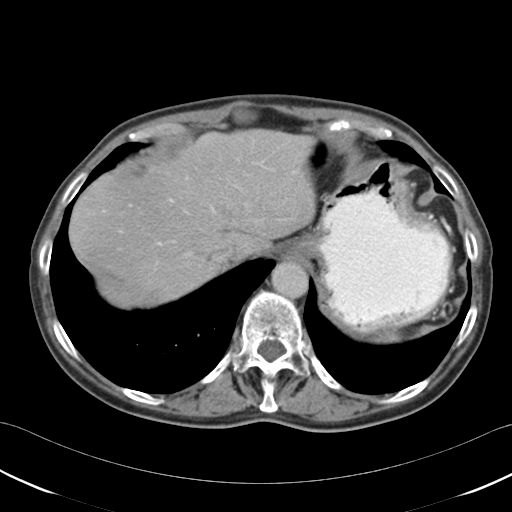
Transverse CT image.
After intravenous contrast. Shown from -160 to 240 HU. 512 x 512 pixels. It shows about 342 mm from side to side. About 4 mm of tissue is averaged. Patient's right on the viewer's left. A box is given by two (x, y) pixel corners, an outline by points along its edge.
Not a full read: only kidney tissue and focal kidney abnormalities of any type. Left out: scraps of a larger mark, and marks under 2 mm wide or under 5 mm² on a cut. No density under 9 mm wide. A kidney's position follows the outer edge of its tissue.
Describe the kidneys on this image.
The slice lies above the level of the kidneys, by about 4 cm; no kidney tissue is cut.